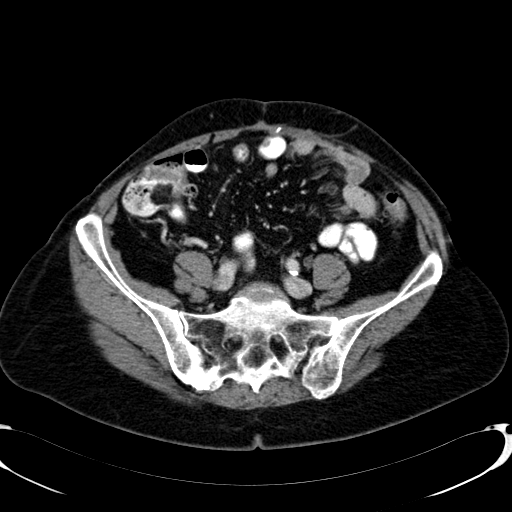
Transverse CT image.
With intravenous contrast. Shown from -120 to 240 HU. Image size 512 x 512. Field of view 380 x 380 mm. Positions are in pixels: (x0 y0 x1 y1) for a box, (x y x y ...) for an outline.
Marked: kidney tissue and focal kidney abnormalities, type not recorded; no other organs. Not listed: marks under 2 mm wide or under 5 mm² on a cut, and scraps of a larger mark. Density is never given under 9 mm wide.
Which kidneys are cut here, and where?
The slice lies below the level of the kidneys, by roughly 6 cm; no kidney tissue is cut.
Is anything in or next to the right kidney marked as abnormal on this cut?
No.
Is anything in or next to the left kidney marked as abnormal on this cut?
No.